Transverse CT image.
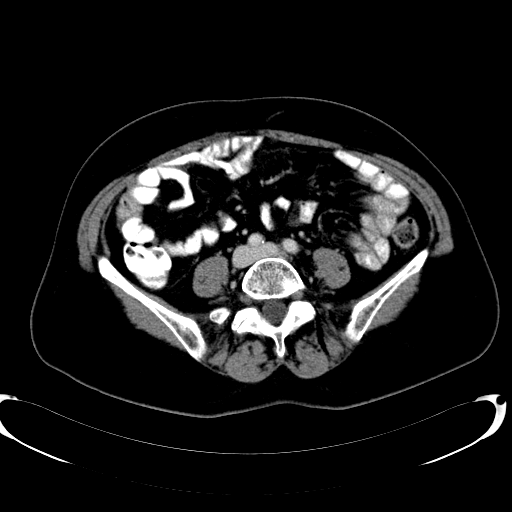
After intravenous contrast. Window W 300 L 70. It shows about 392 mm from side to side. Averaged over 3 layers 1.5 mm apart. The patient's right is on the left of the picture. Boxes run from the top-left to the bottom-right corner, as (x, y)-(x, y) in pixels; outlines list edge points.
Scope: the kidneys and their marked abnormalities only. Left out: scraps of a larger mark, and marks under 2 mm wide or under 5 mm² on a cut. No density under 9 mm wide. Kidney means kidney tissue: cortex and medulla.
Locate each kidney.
The slice lies below the level of the kidneys, by about 3 cm; no kidney tissue is cut.
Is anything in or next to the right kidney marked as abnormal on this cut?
No.
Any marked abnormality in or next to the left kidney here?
No.